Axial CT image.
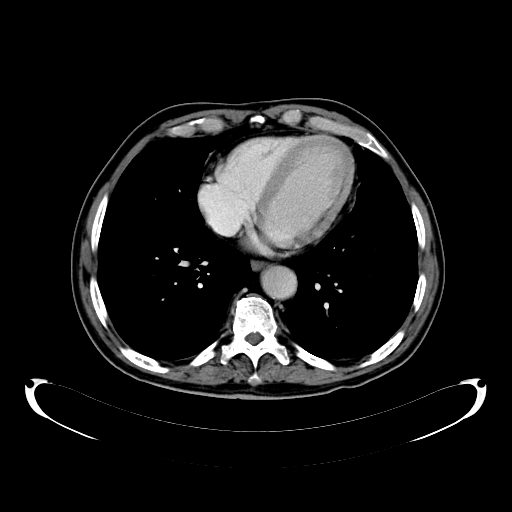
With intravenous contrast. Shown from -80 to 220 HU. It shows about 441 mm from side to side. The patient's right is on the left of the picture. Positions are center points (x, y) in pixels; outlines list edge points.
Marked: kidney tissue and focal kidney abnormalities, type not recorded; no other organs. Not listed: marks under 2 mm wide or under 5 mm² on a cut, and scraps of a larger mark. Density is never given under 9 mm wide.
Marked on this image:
This slice is about 7 cm above the level of the kidneys and shows no kidney.